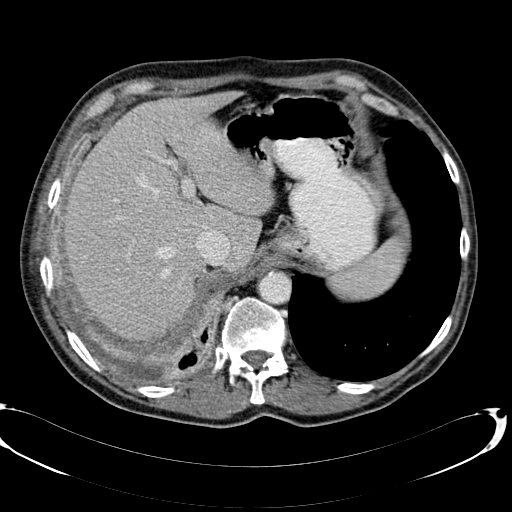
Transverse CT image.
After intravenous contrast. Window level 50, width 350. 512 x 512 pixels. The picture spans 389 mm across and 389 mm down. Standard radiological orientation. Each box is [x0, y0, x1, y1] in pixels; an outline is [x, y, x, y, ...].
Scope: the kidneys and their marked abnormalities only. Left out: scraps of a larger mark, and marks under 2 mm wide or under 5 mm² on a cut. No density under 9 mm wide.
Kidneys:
This slice is less than 3 cm above the level of the kidney and shows no kidney.